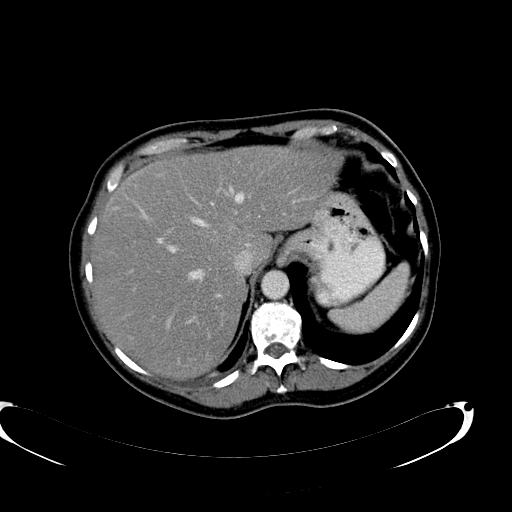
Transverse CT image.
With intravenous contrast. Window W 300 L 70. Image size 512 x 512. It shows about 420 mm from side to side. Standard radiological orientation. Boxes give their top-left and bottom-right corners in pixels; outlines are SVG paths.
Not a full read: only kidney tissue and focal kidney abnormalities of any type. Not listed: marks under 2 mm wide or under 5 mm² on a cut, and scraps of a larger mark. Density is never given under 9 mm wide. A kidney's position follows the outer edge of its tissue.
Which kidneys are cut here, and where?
The slice lies above the level of the kidneys, by less than 3 cm; no kidney tissue is cut.
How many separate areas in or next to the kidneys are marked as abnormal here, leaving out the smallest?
None.